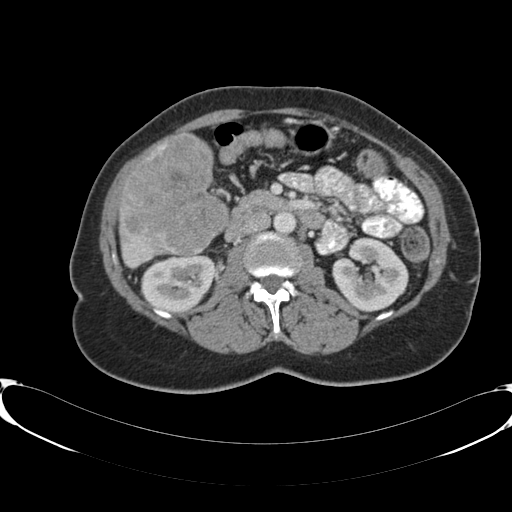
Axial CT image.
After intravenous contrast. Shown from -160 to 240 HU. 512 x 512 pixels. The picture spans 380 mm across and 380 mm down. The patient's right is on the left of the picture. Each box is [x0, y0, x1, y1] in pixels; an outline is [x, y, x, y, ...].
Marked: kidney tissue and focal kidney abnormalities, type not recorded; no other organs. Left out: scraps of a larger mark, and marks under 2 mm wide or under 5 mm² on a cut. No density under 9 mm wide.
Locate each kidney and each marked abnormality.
Right kidney tissue: outline [194, 256, 208, 257, 212, 260, 216, 268, 216, 275, 213, 278, 210, 287, 202, 296, 199, 302, 191, 310, 185, 313, 171, 312, 153, 305, 143, 297, 143, 279, 148, 268, 155, 263, 158, 263, 159, 261, 171, 259, 173, 257]. Left kidney tissue: outline [364, 237, 381, 241, 389, 248, 391, 248, 406, 265, 408, 272, 407, 287, 403, 294, 391, 306, 379, 311, 361, 311, 356, 309, 342, 294, 337, 284, 335, 283, 333, 276, 333, 267, 335, 261, 340, 259, 348, 259, 353, 261, 353, 263, 358, 268, 358, 274, 362, 276, 363, 279, 374, 280, 376, 278, 380, 273, 381, 270, 379, 265, 375, 261, 364, 264, 354, 259, 350, 255, 350, 248, 352, 247, 352, 245, 357, 240].
No focal abnormality is recorded in either kidney on this cut.